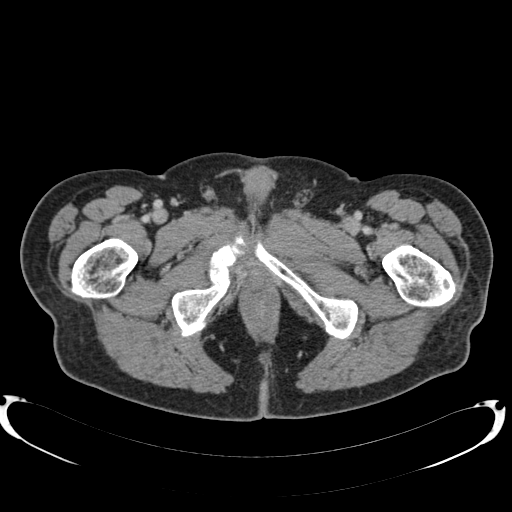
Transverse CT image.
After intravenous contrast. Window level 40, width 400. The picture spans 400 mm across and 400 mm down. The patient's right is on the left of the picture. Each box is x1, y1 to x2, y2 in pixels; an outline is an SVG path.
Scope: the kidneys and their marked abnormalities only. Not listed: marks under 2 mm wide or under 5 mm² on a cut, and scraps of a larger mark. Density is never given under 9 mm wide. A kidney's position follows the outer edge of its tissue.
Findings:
This slice is about 21 cm below the level of the kidneys and shows no kidney.